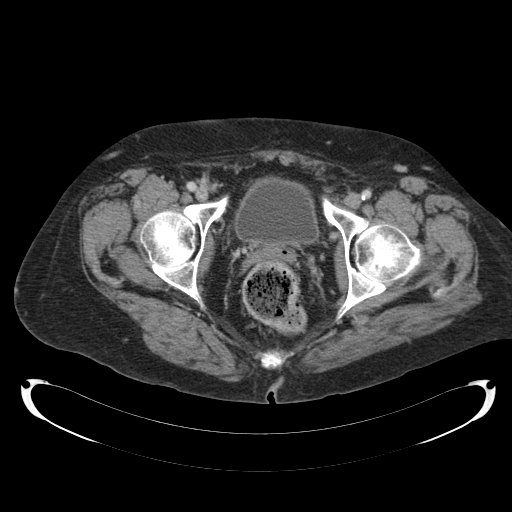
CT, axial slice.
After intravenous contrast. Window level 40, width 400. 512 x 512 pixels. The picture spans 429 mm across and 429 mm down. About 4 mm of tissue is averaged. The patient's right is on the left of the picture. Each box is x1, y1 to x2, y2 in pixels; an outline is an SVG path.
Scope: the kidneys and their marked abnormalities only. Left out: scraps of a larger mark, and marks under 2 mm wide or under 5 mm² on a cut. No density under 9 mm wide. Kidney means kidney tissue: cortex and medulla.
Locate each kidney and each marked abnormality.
The slice lies below the level of the kidney, by roughly 16 cm; no kidney tissue is cut.